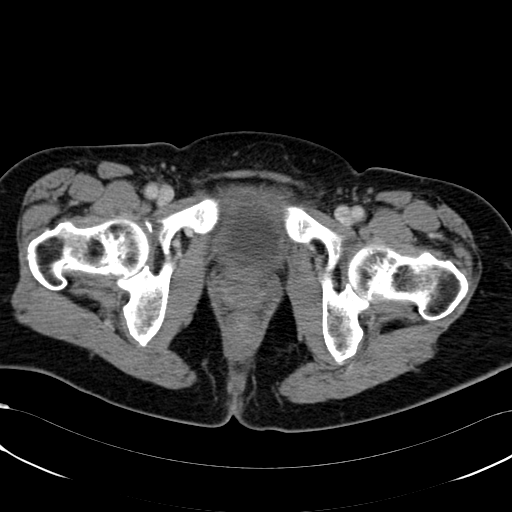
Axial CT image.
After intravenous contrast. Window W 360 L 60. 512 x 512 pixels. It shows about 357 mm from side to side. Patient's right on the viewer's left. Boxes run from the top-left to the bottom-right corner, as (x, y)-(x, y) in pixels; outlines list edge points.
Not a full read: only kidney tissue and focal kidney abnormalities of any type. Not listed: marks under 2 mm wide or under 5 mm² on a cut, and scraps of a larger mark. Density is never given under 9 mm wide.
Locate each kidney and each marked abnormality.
This slice is roughly 15 cm below the level of the kidneys and shows no kidney.